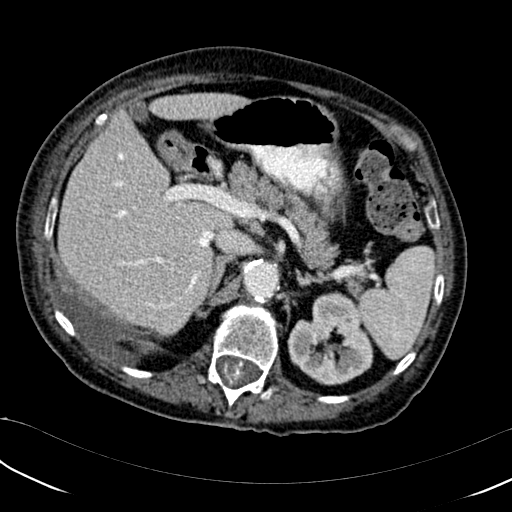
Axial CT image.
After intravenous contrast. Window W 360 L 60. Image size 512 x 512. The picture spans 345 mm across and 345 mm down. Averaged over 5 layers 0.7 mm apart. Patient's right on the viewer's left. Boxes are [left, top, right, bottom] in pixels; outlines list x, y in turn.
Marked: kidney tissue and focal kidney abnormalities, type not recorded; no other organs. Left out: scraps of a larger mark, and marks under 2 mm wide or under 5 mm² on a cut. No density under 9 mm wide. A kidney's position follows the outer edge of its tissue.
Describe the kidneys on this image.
The right renal fossa holds no kidney. Left kidney tissue: outline [329, 294, 340, 294, 353, 301, 361, 317, 361, 330, 364, 332, 365, 336, 370, 341, 372, 347, 371, 367, 364, 374, 353, 378, 347, 383, 342, 383, 342, 385, 324, 385, 320, 381, 316, 381, 314, 378, 310, 377, 308, 374, 306, 374, 291, 361, 291, 356, 289, 355, 288, 350, 289, 332, 292, 330, 292, 328, 298, 321, 311, 322, 315, 317, 316, 300, 318, 298, 323, 297, 324, 295].
No focal abnormality is marked in the left kidney on this image.